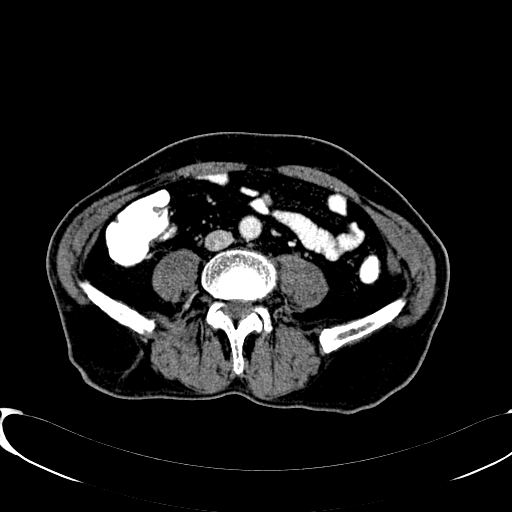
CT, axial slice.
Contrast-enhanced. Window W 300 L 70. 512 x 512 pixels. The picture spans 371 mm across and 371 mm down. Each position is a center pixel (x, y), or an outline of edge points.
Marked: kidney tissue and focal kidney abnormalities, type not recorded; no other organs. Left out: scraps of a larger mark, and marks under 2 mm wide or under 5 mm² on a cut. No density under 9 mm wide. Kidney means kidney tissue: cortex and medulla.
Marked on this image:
The slice lies below the level of the kidneys, by roughly 4 cm; no kidney tissue is cut.